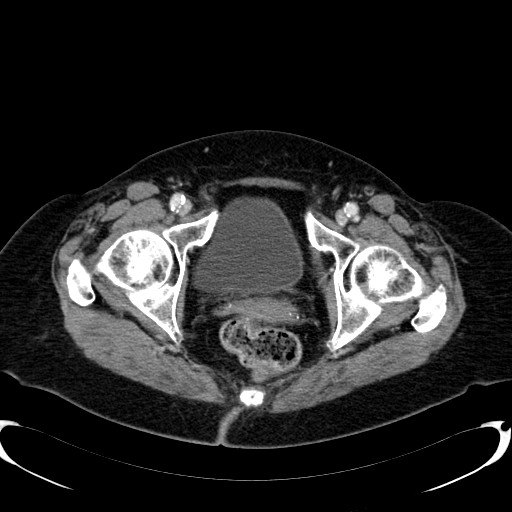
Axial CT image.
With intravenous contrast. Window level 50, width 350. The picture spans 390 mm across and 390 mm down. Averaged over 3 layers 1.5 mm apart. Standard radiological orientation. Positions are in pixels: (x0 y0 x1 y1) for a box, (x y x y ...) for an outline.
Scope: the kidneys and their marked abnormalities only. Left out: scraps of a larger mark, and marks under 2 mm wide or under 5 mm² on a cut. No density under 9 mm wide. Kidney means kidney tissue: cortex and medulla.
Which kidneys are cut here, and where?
This slice is about 17 cm below the level of the kidney and shows no kidney.
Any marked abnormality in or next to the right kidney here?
No.
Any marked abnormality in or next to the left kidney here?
No.